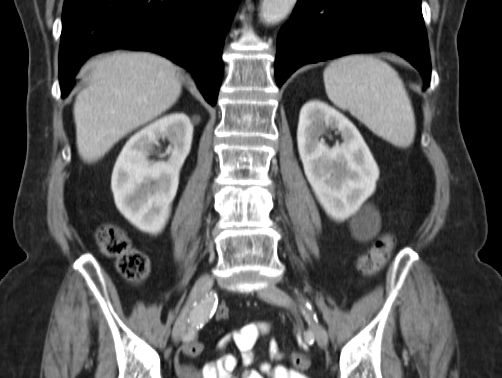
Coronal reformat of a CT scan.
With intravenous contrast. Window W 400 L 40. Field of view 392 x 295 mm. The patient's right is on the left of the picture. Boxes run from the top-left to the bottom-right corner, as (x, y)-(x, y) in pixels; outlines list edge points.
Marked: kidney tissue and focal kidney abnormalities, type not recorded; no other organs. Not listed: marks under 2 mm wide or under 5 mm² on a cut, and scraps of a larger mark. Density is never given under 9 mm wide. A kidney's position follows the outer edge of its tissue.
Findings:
Right kidney tissue: (109, 112)-(195, 237). Left kidney tissue: outline (311, 100) (318, 100) (328, 104) (340, 112) (342, 115) (347, 117) (350, 121) (352, 121) (361, 133) (364, 141) (370, 148) (373, 158) (376, 161) (379, 168) (379, 178) (377, 181) (376, 188) (370, 198) (370, 202) (365, 204) (353, 216) (351, 220) (334, 219) (324, 210) (311, 187) (306, 172) (304, 170) (303, 163) (300, 159) (298, 148) (299, 116) (304, 104).
Focal abnormality of the right kidney, medial upper pole, 9 x 8 mm, at (188, 114)-(202, 127). The left kidney has a focal abnormality of 29 x 24 mm, lateral lower pole, at (350, 204)-(383, 242); attenuation near 10 HU, close to water in density, darker than the nearby kidney tissue (about 140 HU).